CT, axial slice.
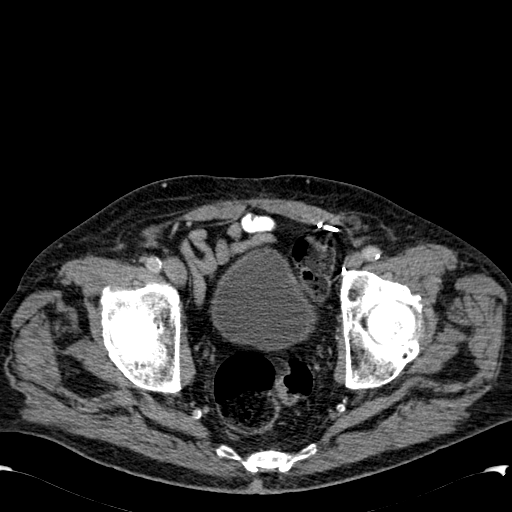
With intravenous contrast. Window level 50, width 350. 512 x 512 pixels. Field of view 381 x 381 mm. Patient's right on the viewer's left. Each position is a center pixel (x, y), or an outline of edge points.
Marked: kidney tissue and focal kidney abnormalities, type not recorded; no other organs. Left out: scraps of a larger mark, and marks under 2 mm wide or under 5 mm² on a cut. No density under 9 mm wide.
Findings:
No kidney is on this slice, which lies about 16 cm below the level of the kidneys.